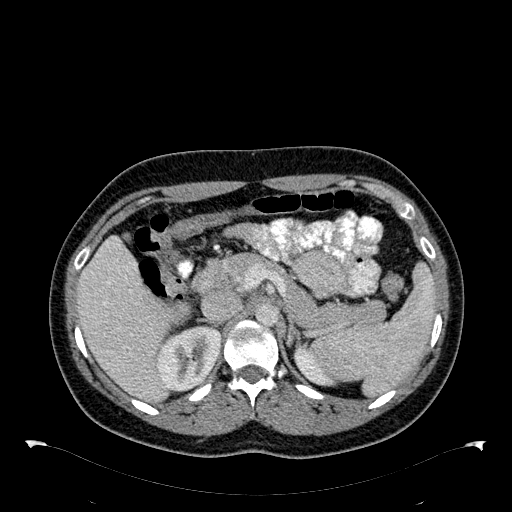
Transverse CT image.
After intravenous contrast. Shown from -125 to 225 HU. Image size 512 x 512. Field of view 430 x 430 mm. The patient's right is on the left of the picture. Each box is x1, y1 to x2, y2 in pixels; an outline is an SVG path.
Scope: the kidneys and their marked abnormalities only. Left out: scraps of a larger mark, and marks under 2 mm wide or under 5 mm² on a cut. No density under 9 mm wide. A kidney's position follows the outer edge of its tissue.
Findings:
Right kidney tissue: x1=157 y1=326 x2=223 y2=393, at the level of its upper pole. Left kidney x1=292 y1=344 x2=337 y2=388, cut through its upper pole.
No focal abnormality is marked in either kidney on this image.